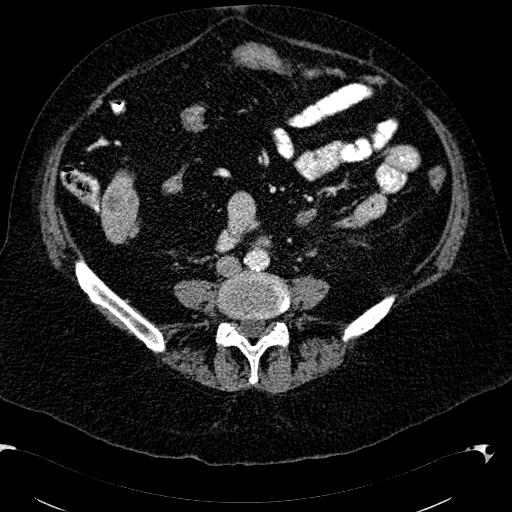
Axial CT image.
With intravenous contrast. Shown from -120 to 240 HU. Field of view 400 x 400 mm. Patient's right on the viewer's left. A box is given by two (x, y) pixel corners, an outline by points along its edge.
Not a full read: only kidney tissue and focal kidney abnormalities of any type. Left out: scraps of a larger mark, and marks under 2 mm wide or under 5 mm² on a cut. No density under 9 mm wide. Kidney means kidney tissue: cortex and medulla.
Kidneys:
This slice is less than 3 cm below the level of the kidneys and shows no kidney.